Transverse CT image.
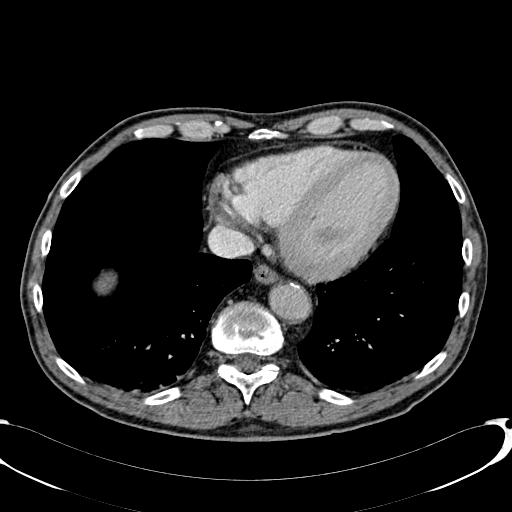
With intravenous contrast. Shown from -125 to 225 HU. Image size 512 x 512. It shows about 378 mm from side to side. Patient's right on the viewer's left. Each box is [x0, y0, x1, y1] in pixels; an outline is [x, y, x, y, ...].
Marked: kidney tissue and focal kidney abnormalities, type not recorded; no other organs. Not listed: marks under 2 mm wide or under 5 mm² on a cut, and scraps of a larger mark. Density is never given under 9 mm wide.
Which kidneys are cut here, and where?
This slice is roughly 7 cm above the level of the kidneys and shows no kidney.
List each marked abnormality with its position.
None.